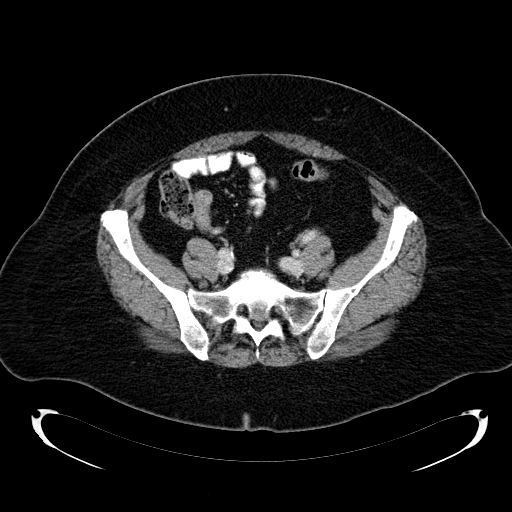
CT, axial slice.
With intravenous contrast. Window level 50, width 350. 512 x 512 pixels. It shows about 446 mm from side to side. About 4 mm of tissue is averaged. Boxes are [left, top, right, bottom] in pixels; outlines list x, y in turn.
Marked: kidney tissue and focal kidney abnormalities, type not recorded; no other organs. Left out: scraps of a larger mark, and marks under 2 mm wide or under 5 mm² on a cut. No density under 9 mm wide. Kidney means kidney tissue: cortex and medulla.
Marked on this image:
The slice lies below the level of the kidneys, by about 6 cm; no kidney tissue is cut.